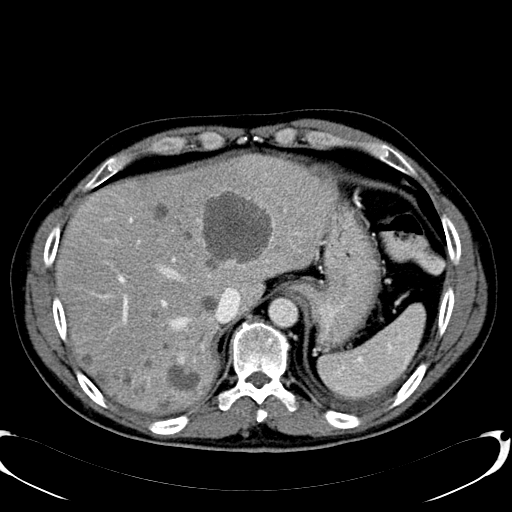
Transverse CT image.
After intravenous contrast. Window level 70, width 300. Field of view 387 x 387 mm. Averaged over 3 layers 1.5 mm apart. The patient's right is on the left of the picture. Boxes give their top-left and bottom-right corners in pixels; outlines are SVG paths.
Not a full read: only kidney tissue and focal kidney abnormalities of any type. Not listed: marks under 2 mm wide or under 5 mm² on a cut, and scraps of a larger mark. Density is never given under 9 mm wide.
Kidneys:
The slice lies above the level of the kidney, by about 3 cm; no kidney tissue is cut.